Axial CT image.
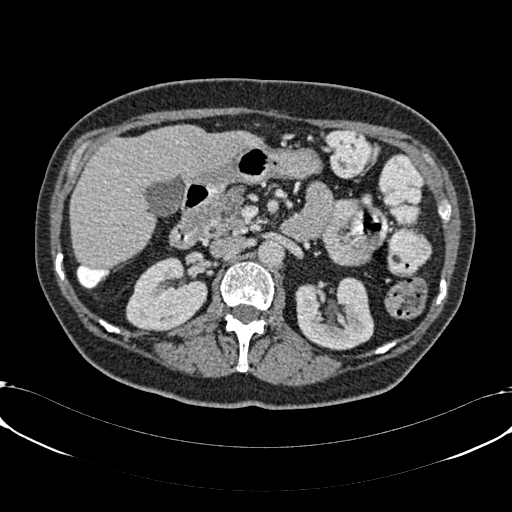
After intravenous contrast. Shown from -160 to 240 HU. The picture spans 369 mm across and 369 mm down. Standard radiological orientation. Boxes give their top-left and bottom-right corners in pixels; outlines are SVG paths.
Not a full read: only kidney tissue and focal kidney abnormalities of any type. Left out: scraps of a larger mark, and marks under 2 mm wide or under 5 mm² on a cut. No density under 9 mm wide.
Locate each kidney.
Right kidney tissue: outline M168 258H176L181 262L183 266V275L181 278H177L176 280L162 285L166 288L172 287L175 290L177 287L188 284L192 281H201L206 285L208 291V296L205 303L189 320L173 329L166 331H155L141 329L133 326L126 315L129 300L134 293V286L136 281L151 266L159 261Z, at the level of its interpolar region. Left kidney tissue: outline M346 277L358 280L365 288L368 295V308L374 322V331L371 338L368 341L350 350H331L309 340L299 329L296 307V291L299 287L303 285H314L317 290V296L321 302L320 309L316 316V321L320 324L326 325L328 329H339L345 323L348 313L338 299V288L342 280Z.
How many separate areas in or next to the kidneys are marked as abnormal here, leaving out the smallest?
None.
No focal abnormality is marked in either kidney on this image.